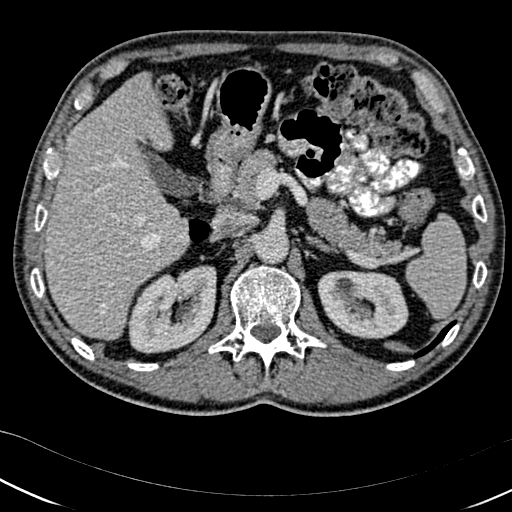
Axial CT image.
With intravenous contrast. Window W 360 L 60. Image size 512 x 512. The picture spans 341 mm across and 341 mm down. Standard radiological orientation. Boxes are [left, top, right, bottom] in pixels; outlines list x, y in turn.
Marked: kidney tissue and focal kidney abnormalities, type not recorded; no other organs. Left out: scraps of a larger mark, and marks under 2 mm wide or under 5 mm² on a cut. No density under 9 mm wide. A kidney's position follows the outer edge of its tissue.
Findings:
Right kidney [129, 264, 218, 355]. Left kidney tissue: [316, 270, 410, 340].
- 11 x 10 mm focal abnormality of the left kidney, anteromedial part, at [336, 276, 354, 293]; attenuation near 0 HU, near water density.
The right kidney shows no marked focal abnormality here.